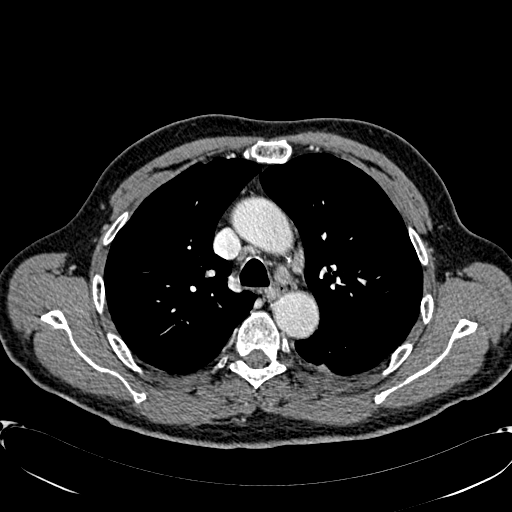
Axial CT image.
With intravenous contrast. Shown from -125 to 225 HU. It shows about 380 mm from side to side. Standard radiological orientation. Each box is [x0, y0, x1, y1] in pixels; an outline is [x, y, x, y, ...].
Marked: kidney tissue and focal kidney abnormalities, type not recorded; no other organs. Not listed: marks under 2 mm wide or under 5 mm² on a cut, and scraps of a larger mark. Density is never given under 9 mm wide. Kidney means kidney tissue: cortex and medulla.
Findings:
This slice is about 18 cm above the level of the kidney and shows no kidney.